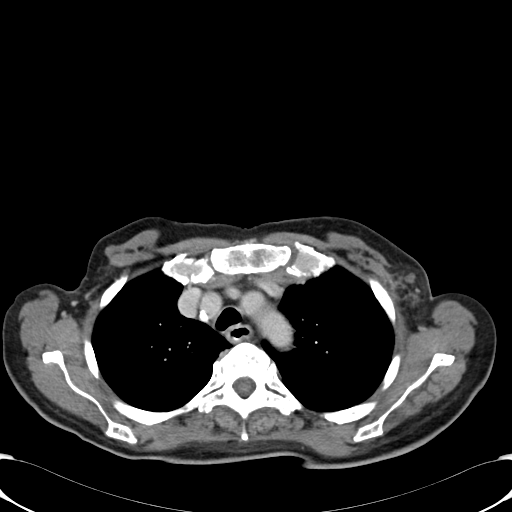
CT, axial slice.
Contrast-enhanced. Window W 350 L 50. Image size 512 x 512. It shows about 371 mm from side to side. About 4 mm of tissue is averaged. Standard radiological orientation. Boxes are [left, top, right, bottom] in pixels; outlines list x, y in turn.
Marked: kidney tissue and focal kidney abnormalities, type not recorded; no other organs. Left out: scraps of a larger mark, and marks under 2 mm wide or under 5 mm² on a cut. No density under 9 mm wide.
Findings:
No kidney is on this slice, which lies about 24 cm above the level of the kidneys.